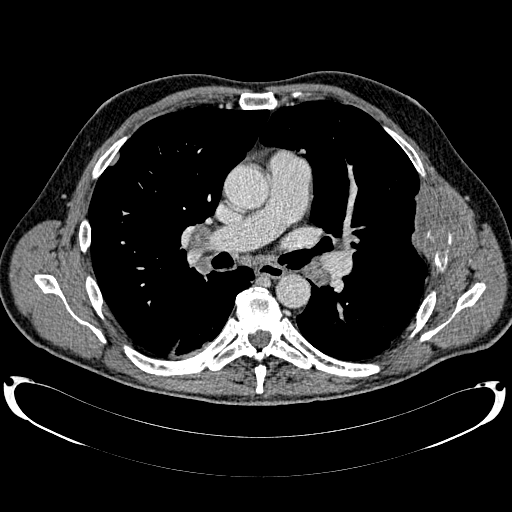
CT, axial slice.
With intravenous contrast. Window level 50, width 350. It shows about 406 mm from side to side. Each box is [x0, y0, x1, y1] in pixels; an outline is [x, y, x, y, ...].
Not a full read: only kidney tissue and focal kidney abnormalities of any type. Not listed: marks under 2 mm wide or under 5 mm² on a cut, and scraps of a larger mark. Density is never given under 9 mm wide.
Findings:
This slice is roughly 16 cm above the level of the kidneys and shows no kidney.